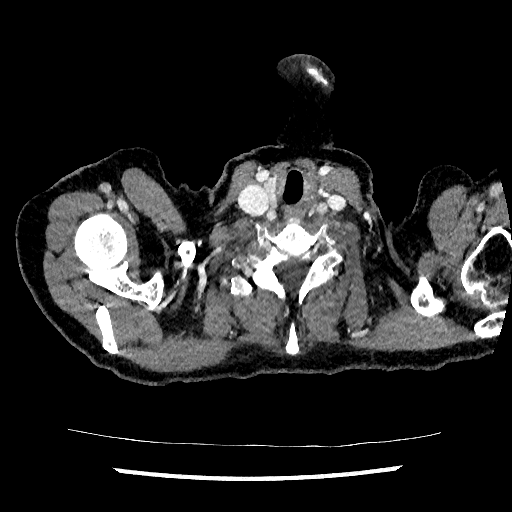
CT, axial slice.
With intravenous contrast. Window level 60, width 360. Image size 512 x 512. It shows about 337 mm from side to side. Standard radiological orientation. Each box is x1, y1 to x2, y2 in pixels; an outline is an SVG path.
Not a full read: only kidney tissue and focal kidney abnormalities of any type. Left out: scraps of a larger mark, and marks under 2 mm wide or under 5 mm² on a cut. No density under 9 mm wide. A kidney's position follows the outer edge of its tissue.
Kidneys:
The slice lies above the level of the kidneys, by roughly 28 cm; no kidney tissue is cut.